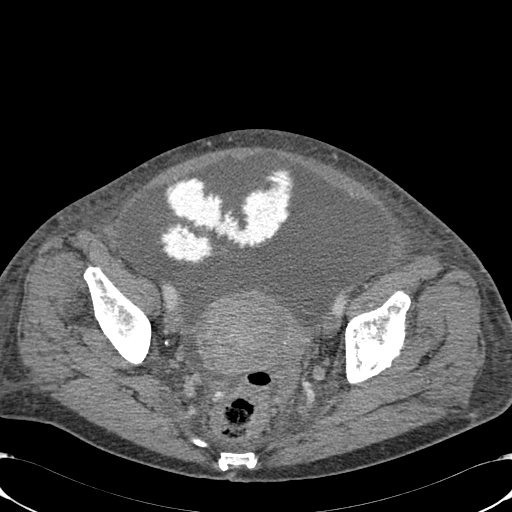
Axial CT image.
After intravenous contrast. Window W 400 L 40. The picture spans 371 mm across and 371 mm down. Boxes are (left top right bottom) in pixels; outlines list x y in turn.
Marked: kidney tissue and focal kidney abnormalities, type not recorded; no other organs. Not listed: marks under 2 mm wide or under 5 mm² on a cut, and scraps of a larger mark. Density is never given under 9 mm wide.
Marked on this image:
No kidney is on this slice, which lies roughly 11 cm below the level of the kidneys.